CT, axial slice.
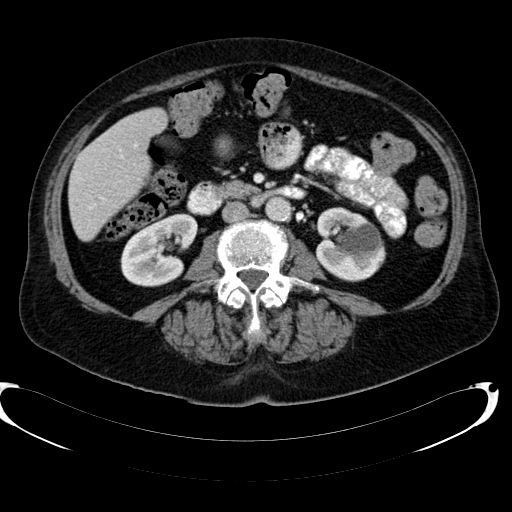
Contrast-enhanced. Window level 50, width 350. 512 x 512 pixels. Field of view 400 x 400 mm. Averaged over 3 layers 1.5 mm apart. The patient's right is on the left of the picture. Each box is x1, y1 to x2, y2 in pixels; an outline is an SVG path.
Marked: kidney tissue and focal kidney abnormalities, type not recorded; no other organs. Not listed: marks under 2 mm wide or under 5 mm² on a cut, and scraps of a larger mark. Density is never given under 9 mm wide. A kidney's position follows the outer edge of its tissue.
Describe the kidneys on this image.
The right renal parenchyma is at x1=120 y1=212 x2=200 y2=287. Left kidney tissue: outline M333 208H343L353 213L359 214L364 216L370 223L361 224L346 231L344 227L340 225H334L330 229L331 233L328 237L329 240L337 246H341V249L346 256H370L379 248L380 245L385 249V259L379 267V269L373 275L365 280L348 281L341 279L327 271L316 256L318 246L324 240V237L318 231L319 217L324 211Z.
Focal abnormality of the left kidney, lateral part, 33 mm, at x1=340 y1=223 x2=381 y2=258; about 15 HU inside, near water density, darker than the nearby kidney tissue (about 105 HU).
The right kidney shows no marked focal abnormality here.